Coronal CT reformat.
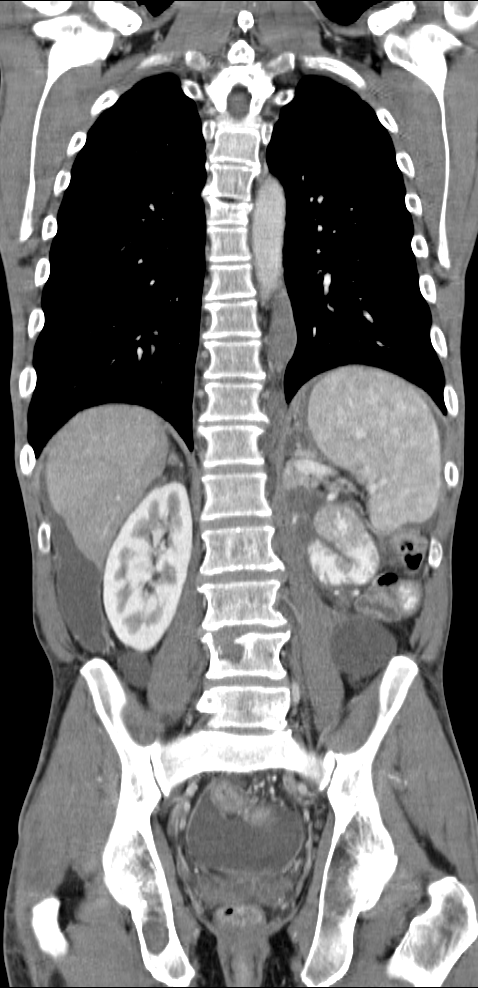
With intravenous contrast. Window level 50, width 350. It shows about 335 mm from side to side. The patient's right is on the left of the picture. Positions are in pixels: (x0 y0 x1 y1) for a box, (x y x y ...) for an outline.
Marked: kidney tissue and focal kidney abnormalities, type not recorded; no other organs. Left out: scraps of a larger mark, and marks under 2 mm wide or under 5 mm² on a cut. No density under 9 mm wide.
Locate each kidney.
Right kidney tissue: (101 478 195 654). There is no left kidney.
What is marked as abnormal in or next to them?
No focal abnormality is marked in the right kidney on this image.